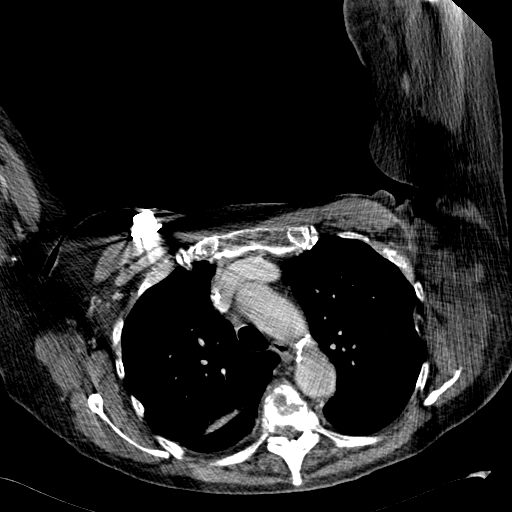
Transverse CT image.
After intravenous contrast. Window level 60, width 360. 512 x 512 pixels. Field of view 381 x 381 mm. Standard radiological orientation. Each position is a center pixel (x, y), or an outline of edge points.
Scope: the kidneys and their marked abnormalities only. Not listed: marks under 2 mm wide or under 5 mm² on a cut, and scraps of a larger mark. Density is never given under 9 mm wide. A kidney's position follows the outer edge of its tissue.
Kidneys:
No kidney is on this slice, which lies roughly 15 cm above the level of the kidneys.